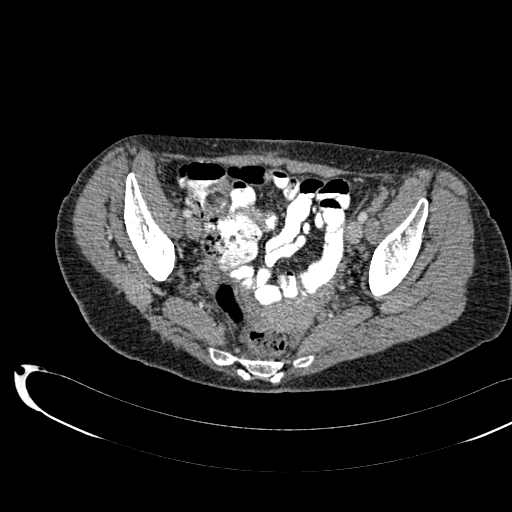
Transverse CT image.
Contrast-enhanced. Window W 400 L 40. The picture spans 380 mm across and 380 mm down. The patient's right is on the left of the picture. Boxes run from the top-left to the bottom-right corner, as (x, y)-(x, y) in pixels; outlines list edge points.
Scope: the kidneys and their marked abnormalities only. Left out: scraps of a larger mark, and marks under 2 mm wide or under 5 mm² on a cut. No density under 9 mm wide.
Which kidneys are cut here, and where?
The slice lies below the level of the kidneys, by about 15 cm; no kidney tissue is cut.
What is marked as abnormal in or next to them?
None.